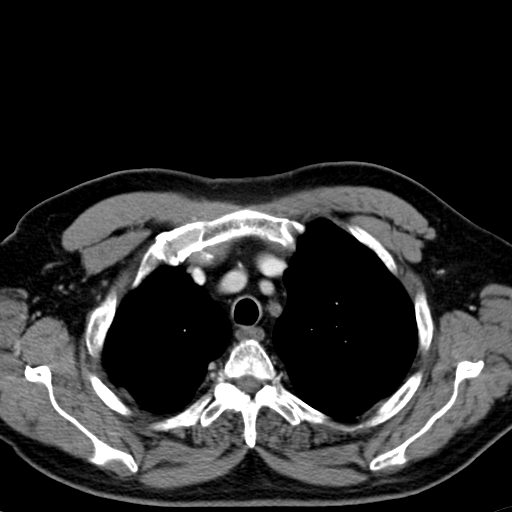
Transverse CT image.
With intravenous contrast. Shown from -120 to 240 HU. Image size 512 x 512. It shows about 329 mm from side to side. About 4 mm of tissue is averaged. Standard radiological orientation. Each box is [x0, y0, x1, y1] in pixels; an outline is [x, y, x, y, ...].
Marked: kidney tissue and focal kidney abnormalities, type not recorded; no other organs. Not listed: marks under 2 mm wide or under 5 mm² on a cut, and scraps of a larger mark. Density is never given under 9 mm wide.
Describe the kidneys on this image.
The slice lies above the level of the kidneys, by about 19 cm; no kidney tissue is cut.